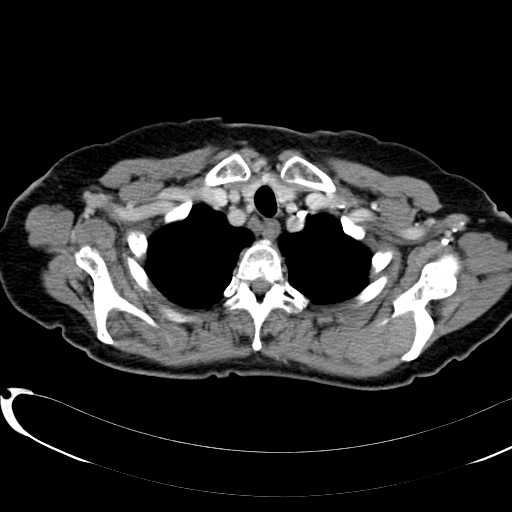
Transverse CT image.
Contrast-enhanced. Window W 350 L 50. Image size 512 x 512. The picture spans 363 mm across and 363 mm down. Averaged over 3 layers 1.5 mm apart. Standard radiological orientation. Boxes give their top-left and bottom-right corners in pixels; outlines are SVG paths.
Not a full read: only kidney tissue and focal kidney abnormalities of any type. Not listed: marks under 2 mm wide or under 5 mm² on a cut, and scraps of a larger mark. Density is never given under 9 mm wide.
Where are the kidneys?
No kidney is on this slice, which lies roughly 24 cm above the level of the kidneys.
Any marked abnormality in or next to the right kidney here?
No.
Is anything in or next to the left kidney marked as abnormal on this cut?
No.